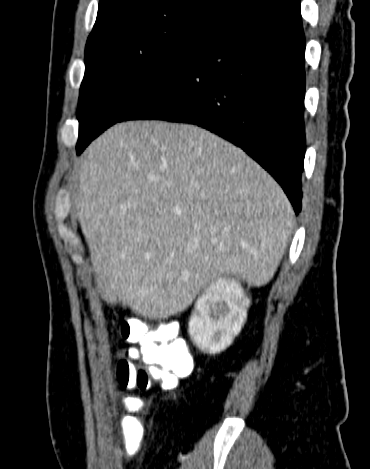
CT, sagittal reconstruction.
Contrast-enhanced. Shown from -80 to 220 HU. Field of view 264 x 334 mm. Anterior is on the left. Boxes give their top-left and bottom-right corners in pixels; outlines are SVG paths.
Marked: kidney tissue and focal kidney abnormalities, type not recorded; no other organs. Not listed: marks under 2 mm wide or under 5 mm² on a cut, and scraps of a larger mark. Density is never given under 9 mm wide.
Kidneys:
Right kidney tissue: outline M210 280H238L242 291L251 301L250 307L247 311L246 320L242 327V330L239 333V335L233 340L231 345L224 349L221 353H204L197 349L188 336V323L193 317V311L196 306V301L201 296Z.
No focal abnormality is marked in the right kidney on this image.